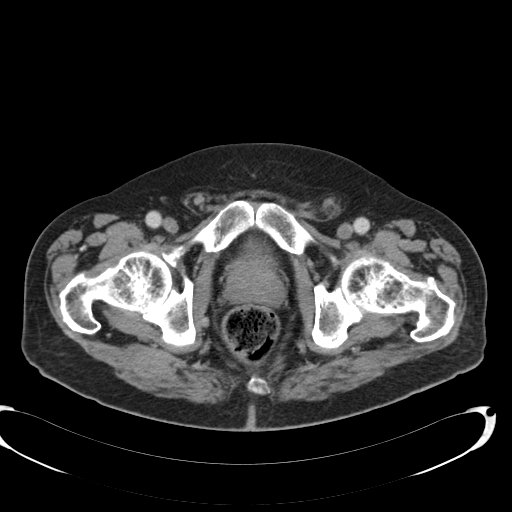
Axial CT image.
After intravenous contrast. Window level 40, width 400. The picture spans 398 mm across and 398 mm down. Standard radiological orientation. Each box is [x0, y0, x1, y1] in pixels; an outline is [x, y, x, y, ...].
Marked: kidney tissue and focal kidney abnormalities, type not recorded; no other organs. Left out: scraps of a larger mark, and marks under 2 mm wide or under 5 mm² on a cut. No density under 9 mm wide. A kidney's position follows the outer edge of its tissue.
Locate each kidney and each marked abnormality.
This slice is roughly 20 cm below the level of the kidneys and shows no kidney.